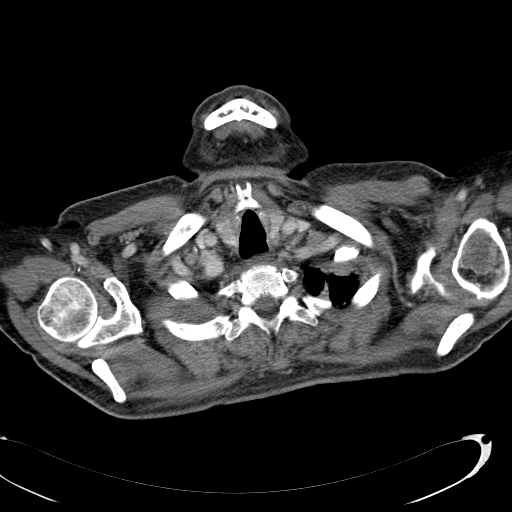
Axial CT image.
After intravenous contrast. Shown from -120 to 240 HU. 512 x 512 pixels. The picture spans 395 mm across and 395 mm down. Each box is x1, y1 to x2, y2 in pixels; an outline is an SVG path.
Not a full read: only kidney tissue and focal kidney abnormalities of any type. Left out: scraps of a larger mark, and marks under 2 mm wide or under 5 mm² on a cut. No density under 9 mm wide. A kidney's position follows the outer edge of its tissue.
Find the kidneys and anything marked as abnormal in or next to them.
This slice is roughly 24 cm above the level of the kidneys and shows no kidney.